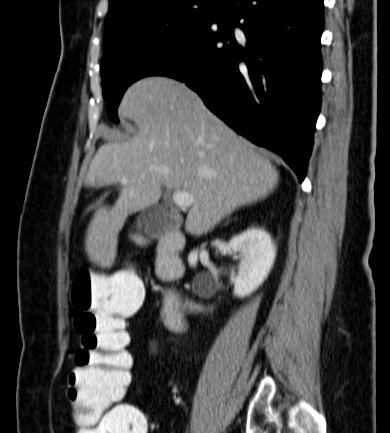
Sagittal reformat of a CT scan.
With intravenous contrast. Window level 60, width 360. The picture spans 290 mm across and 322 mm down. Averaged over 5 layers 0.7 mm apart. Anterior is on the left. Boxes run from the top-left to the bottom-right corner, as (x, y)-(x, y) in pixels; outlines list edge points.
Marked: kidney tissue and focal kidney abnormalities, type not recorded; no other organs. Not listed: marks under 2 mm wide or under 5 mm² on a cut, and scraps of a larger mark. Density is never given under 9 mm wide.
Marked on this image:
Right kidney (224, 223)-(277, 297).